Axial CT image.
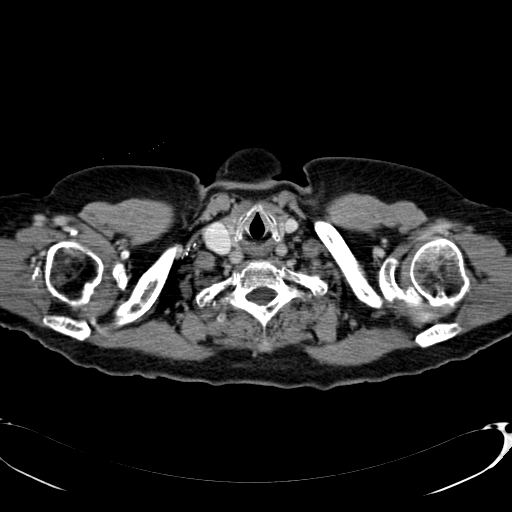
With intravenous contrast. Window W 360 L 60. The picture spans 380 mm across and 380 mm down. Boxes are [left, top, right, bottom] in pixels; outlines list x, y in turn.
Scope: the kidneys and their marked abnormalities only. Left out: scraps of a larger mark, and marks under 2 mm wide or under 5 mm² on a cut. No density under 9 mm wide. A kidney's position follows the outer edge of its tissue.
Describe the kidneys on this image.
The slice lies above the level of the kidneys, by about 27 cm; no kidney tissue is cut.